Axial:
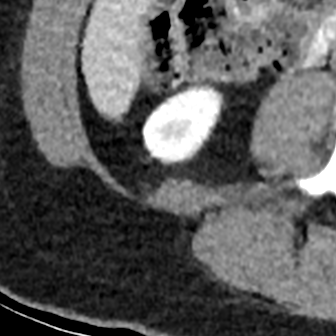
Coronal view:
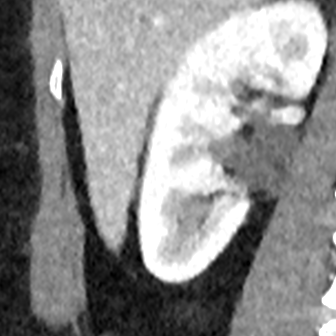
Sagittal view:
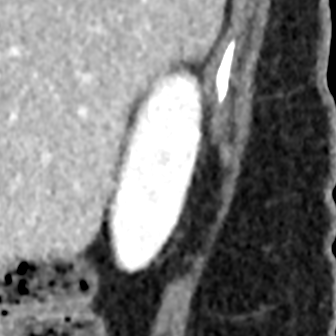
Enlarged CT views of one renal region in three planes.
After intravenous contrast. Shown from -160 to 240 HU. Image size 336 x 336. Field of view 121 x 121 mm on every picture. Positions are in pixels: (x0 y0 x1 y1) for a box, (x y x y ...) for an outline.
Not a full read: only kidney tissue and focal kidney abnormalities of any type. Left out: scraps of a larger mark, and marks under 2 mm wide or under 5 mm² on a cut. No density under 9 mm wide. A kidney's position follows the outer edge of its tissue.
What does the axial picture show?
Right kidney tissue: outline (193 87 211 87 218 91 221 97 221 113 214 127 196 155 190 159 183 161 162 161 157 159 148 150 145 144 143 129 147 120 164 102 184 90 191 89); the slice crosses its lower pole.
No abnormality is recorded in the right kidney on this cut.
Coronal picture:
Right kidney tissue: outline (285 0 301 0 310 4 318 11 324 21 324 26 327 32 327 46 319 76 309 92 303 97 295 97 286 90 277 87 268 87 263 89 249 88 246 90 244 95 234 97 234 103 229 108 229 110 233 114 240 116 237 128 240 152 230 161 225 173 226 176 236 186 244 190 243 198 251 203 245 213 243 220 237 226 232 238 206 268 186 282 163 282 154 276 147 268 141 253 138 233 140 218 140 189 149 161 151 147 150 133 159 114 159 105 176 70 191 52 197 38 202 33 223 20 237 17 267 4).
The right kidney shows no marked abnormality here.
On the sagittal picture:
Right kidney tissue: outline (167 76 189 76 196 82 201 91 202 95 199 103 201 116 198 153 192 170 192 178 187 191 188 194 173 234 167 239 161 251 148 264 135 270 127 270 122 268 115 258 115 248 113 244 113 220 115 216 115 191 118 185 117 181 128 158 130 148 129 132 144 107 146 96 149 92 155 90).
No focal abnormality is marked in the right kidney on this image.